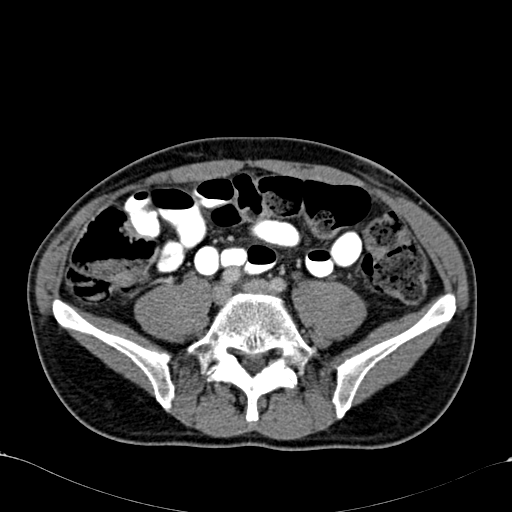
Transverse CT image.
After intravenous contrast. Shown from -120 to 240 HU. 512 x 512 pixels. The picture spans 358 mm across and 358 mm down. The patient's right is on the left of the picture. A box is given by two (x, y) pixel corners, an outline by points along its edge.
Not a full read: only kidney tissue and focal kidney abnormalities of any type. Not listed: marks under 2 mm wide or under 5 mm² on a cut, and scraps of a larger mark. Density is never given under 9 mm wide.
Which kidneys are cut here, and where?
No kidney is on this slice, which lies about 3 cm below the level of the kidney.
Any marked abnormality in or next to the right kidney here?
No.
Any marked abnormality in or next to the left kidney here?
No.